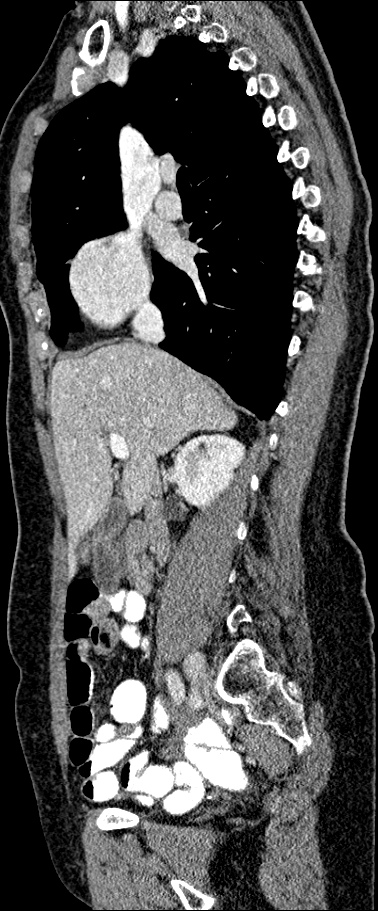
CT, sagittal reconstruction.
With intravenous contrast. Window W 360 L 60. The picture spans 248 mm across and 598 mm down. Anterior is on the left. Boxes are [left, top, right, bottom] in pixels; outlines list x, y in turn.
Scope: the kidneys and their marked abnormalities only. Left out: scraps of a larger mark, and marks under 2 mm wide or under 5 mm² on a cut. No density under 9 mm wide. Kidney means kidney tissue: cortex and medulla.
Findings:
The right renal parenchyma is at [166, 432, 249, 510].
No focal lesion is recorded in the right kidney on this cut.